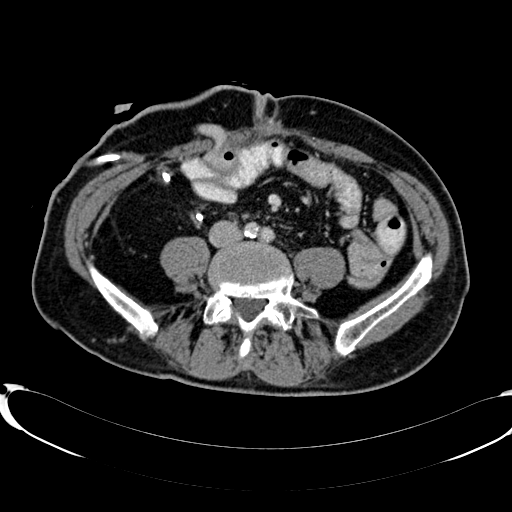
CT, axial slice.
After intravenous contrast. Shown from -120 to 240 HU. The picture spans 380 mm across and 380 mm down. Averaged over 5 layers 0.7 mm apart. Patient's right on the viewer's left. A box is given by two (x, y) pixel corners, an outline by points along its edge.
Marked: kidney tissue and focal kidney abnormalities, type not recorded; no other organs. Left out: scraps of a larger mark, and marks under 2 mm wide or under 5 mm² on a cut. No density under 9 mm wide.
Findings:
No kidney is on this slice, which lies less than 3 cm below the level of the kidney.